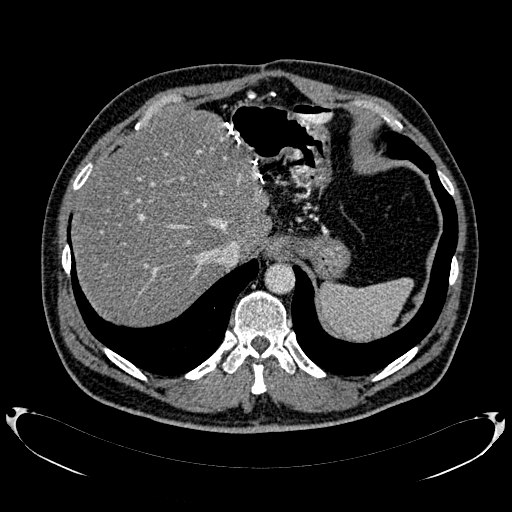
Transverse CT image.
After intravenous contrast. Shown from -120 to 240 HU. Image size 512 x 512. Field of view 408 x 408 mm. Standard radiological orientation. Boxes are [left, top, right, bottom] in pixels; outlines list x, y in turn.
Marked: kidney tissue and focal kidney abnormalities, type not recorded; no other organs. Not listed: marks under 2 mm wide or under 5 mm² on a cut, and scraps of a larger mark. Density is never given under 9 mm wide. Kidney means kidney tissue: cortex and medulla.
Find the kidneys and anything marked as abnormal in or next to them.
This slice is roughly 7 cm above the level of the kidneys and shows no kidney.